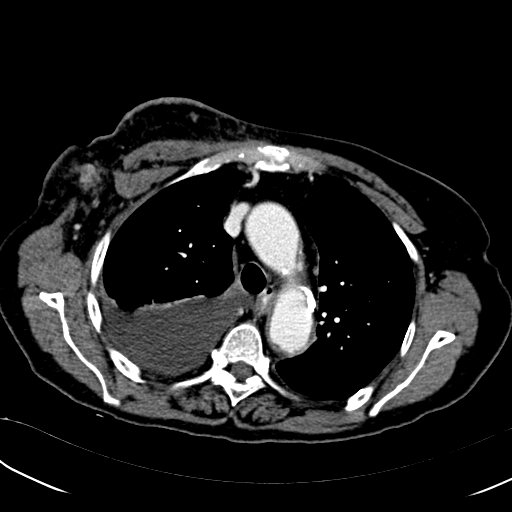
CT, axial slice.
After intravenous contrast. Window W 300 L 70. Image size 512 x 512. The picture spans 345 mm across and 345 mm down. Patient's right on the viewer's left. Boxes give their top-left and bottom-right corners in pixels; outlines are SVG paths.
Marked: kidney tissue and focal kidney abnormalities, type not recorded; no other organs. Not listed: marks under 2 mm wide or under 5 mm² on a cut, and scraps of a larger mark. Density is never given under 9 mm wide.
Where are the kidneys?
The slice lies above the level of the kidney, by about 17 cm; no kidney tissue is cut.
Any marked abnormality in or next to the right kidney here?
No.
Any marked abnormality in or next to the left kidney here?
No.